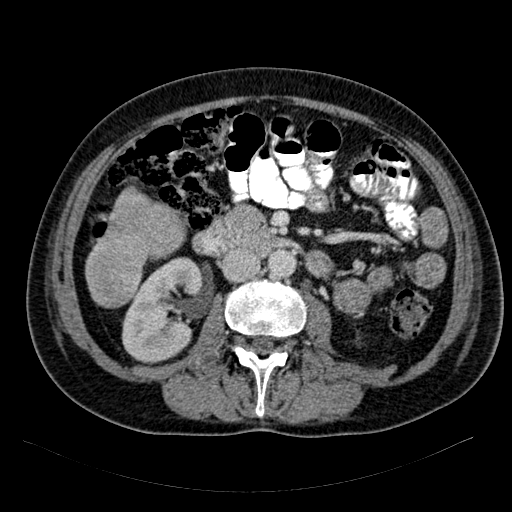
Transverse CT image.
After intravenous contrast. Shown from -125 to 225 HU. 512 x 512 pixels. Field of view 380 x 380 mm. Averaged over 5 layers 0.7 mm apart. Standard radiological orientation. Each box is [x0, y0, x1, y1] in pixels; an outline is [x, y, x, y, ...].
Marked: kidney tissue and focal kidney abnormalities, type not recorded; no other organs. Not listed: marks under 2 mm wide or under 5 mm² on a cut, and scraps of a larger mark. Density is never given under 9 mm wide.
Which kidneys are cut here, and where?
The right renal parenchyma is at [120, 257, 203, 364], at the level of its mid portion. This cut lies at the very end of the left kidney.
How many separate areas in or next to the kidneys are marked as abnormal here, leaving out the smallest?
None.
No focal lesion is recorded in the right kidney on this cut.